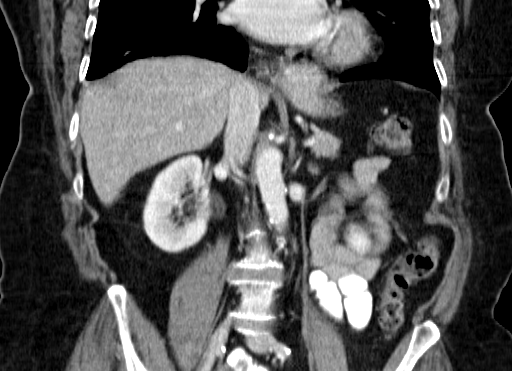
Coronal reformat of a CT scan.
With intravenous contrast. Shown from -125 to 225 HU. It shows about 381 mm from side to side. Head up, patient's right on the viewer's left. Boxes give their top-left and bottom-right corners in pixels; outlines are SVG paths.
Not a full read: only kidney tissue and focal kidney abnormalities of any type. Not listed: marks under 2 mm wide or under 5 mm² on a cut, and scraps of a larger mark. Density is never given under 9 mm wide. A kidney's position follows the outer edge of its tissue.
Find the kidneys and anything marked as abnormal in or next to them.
The right renal parenchyma is at x1=142 y1=154 x2=212 y2=254. Left kidney tissue: x1=345 y1=224 x2=372 y2=255.
No lesion is recorded in either kidney on this cut.